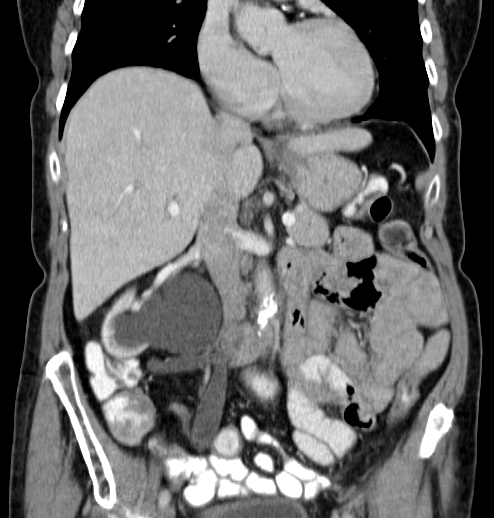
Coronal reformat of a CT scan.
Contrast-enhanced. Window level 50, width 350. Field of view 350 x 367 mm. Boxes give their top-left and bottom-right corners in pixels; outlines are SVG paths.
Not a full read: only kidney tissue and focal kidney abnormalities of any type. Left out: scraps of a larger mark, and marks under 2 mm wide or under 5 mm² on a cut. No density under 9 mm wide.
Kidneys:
Right kidney x1=99 y1=289 x2=150 y2=360. No left kidney on this image.
No lesion is recorded in the right kidney on this cut.